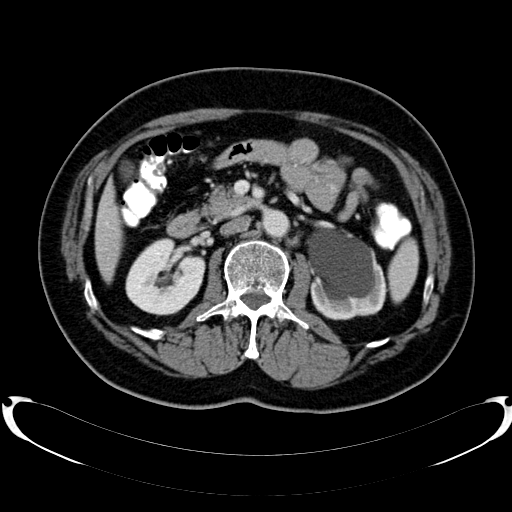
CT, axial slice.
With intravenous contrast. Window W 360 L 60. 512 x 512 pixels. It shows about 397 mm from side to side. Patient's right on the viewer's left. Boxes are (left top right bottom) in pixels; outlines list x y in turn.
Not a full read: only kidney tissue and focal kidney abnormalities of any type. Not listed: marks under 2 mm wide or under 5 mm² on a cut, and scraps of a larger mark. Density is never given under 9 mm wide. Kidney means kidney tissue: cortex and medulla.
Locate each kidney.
Right kidney tissue: outline (161 240 173 241 174 248 169 256 169 261 156 278 155 284 153 284 157 285 155 287 156 288 170 288 171 288 169 286 173 286 175 284 175 281 177 280 177 277 183 274 182 264 184 259 188 257 201 258 205 263 205 270 199 290 186 306 184 306 181 310 170 314 157 315 142 310 129 299 126 293 126 278 128 277 128 274 132 269 133 264 139 257 139 255 144 250 149 248 152 244). Left kidney tissue: outline (377 264 382 270 386 286 385 299 383 301 381 309 380 308 377 313 371 315 355 316 345 320 334 320 332 318 325 316 316 308 312 300 313 282 318 281 324 291 332 298 365 296 371 291 374 285 373 266), cut through its interpolar region.
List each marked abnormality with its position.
No lesion is recorded in either kidney on this cut.